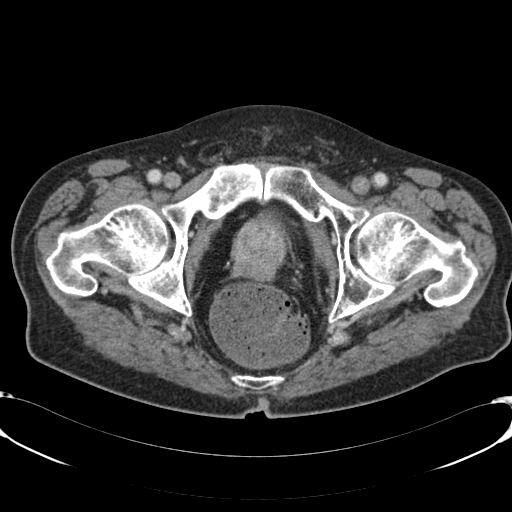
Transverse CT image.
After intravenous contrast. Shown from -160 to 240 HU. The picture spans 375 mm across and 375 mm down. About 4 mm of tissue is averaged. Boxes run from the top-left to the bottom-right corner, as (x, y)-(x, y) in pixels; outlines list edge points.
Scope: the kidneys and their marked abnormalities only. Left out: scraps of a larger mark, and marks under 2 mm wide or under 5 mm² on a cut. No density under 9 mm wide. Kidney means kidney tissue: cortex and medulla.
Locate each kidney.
No kidney is on this slice, which lies roughly 18 cm below the level of the kidneys.
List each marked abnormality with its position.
None.